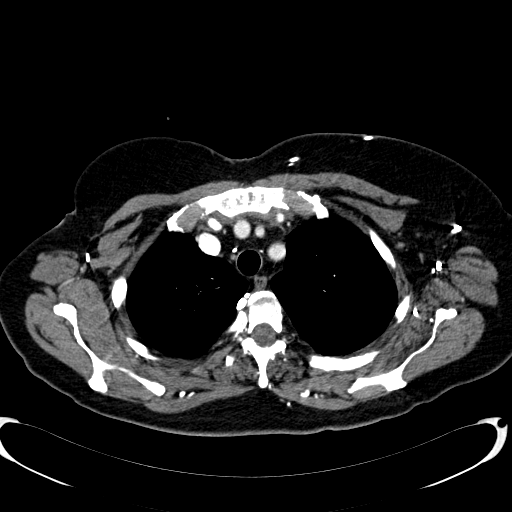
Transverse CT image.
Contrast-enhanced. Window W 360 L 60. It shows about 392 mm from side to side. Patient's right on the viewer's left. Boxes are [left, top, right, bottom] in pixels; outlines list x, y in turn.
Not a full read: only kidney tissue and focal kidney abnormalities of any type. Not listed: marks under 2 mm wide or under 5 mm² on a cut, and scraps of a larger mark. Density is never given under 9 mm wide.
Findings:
No kidney is on this slice, which lies about 24 cm above the level of the kidneys.